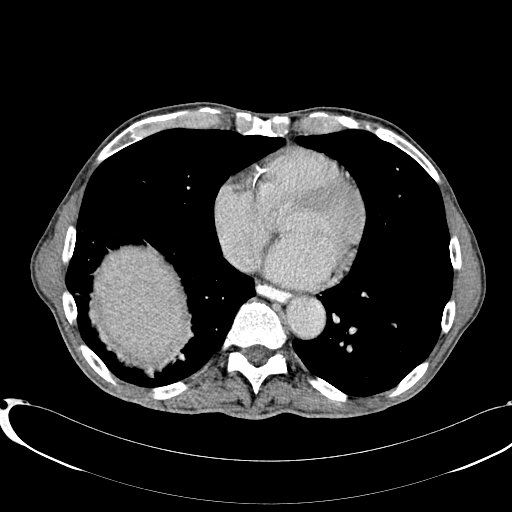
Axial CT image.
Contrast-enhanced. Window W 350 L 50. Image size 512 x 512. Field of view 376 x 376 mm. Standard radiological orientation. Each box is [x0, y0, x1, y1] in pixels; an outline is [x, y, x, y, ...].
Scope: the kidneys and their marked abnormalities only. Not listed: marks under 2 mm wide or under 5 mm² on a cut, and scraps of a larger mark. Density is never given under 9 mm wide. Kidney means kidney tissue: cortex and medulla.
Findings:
This slice is about 7 cm above the level of the kidneys and shows no kidney.